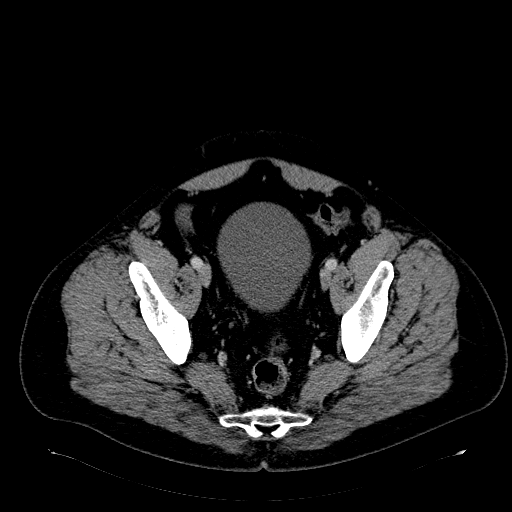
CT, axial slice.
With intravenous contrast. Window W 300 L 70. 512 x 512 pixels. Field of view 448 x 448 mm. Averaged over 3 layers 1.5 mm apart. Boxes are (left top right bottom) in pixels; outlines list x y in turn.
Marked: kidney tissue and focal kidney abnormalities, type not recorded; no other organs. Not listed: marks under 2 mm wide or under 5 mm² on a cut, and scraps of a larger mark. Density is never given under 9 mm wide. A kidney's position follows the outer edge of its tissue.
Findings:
No kidney is on this slice, which lies about 16 cm below the level of the kidneys.